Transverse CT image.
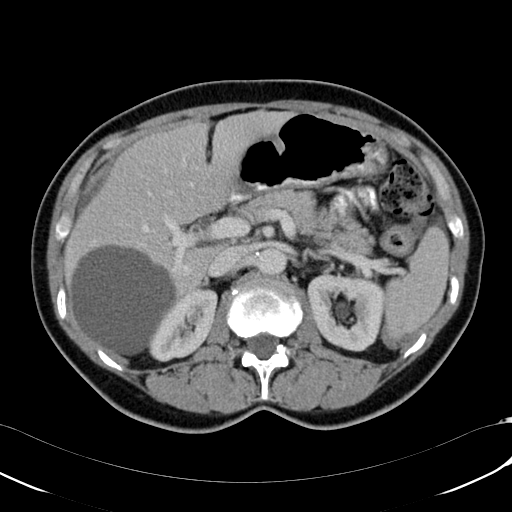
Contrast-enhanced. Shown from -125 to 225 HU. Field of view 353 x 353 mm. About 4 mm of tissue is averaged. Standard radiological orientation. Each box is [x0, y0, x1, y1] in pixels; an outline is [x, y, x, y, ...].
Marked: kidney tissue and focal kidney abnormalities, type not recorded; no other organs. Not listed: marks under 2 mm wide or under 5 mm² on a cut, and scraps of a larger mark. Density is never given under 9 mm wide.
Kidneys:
Right kidney tissue: outline [201, 291, 211, 291, 217, 295, 217, 305, 214, 312, 211, 330, 209, 331, 208, 335, 202, 344, 184, 357, 176, 357, 169, 361, 160, 361, 157, 360, 157, 358, 154, 358, 155, 356, 151, 352, 151, 344, 159, 326, 172, 309, 182, 300, 193, 293], cut through its upper pole. Left kidney tissue: outline [322, 275, 332, 275, 343, 278, 355, 277, 358, 279, 371, 281, 381, 290, 383, 294, 383, 308, 381, 311, 380, 326, 374, 342, 365, 349, 361, 351, 343, 349, 339, 346, 332, 344, 320, 331, 314, 315, 313, 308, 310, 304, 308, 285, 313, 279].
No focal abnormality is marked in either kidney on this image.